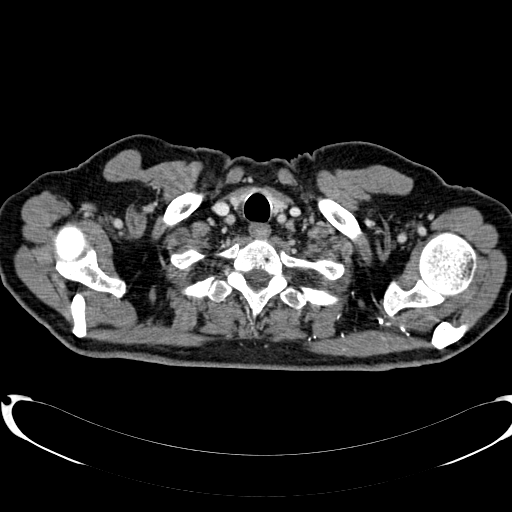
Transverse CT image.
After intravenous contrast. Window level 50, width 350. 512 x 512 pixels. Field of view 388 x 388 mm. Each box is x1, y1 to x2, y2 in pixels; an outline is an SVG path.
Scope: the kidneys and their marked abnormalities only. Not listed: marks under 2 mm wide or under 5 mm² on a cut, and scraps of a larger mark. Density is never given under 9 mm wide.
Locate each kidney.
No kidney is on this slice, which lies about 29 cm above the level of the kidneys.
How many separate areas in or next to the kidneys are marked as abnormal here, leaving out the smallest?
None.